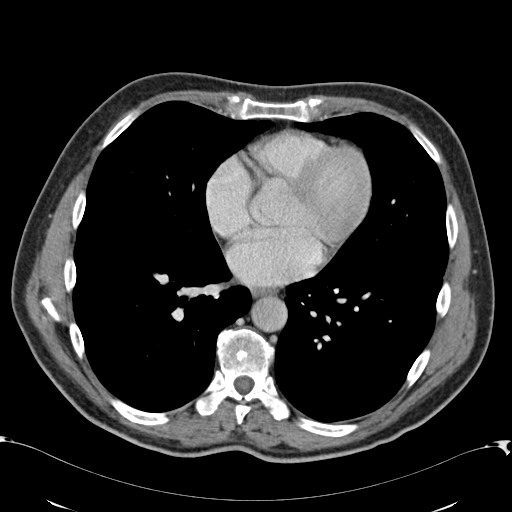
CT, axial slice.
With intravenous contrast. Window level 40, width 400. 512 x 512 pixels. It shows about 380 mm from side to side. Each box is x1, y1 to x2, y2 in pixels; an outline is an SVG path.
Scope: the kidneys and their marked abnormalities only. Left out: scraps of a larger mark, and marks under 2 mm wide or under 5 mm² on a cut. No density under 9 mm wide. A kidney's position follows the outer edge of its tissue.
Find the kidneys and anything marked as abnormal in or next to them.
The slice lies above the level of the kidneys, by about 8 cm; no kidney tissue is cut.